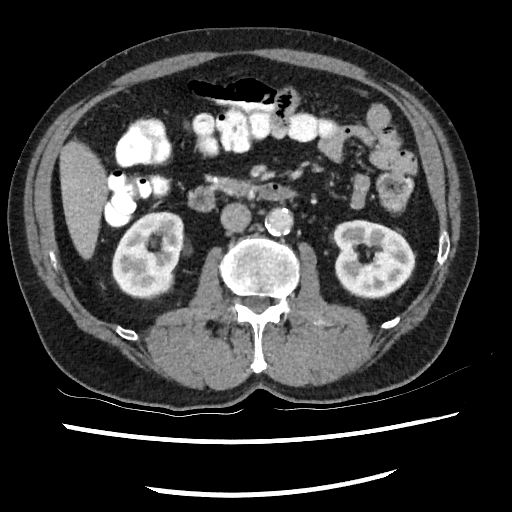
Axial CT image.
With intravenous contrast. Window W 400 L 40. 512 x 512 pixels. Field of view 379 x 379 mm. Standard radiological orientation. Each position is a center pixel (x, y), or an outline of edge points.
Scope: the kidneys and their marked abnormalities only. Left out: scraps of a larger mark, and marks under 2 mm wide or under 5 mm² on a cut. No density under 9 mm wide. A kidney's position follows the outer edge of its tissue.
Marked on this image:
Right kidney tissue: outline (158, 212) (169, 212) (173, 215) (177, 215) (180, 217) (182, 223) (184, 224) (184, 242) (182, 243) (180, 257) (178, 258) (177, 265) (174, 267) (172, 273) (172, 288) (168, 292) (152, 297) (151, 299) (142, 299) (141, 297) (132, 296) (129, 293) (124, 292) (120, 288) (115, 278) (113, 277) (113, 257) (115, 256) (116, 249) (118, 248) (120, 240) (122, 239) (124, 234) (143, 216) (149, 215) (150, 213). Left kidney tissue: outline (354, 220) (365, 220) (366, 222) (381, 224) (382, 226) (388, 227) (391, 230) (396, 231) (398, 234) (403, 236) (407, 240) (409, 246) (411, 247) (413, 256) (415, 257) (415, 266) (413, 267) (411, 276) (399, 289) (390, 293) (388, 296) (362, 297) (354, 295) (340, 284) (339, 279) (336, 276) (335, 262) (340, 252) (340, 250) (335, 242) (335, 230) (339, 224) (353, 222).
No focal abnormality is marked in either kidney on this image.